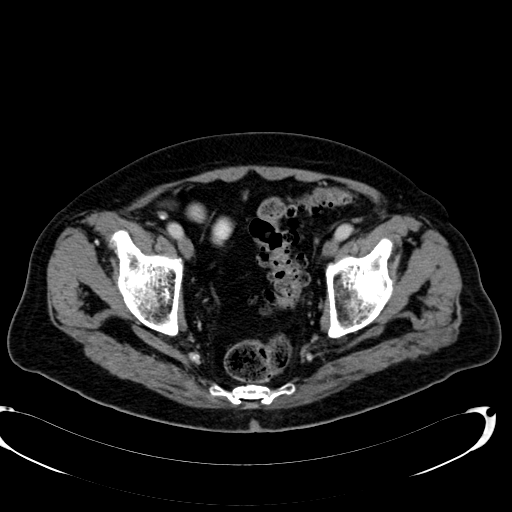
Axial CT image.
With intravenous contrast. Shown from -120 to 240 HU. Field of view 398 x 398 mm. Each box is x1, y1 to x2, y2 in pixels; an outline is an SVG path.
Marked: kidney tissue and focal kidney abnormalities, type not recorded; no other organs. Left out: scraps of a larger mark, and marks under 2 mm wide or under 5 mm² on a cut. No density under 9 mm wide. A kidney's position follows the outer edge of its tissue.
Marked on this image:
The slice lies below the level of the kidneys, by about 16 cm; no kidney tissue is cut.